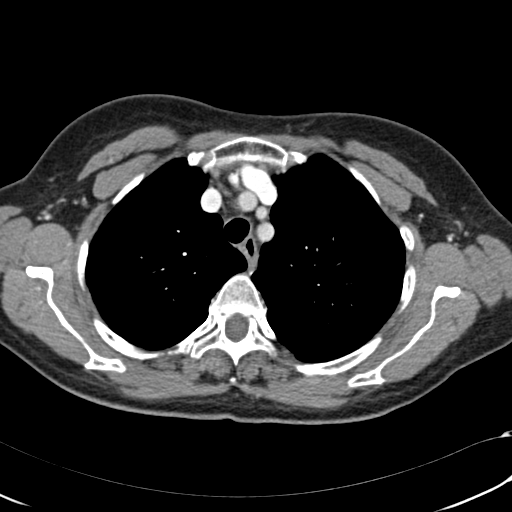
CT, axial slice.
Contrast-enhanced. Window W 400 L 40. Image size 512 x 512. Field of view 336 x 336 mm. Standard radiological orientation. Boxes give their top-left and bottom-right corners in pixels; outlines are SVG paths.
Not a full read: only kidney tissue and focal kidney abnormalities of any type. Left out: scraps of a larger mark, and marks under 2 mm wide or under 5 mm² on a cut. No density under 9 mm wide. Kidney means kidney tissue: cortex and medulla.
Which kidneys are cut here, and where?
The slice lies above the level of the kidneys, by about 21 cm; no kidney tissue is cut.
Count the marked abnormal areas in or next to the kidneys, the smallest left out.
None.